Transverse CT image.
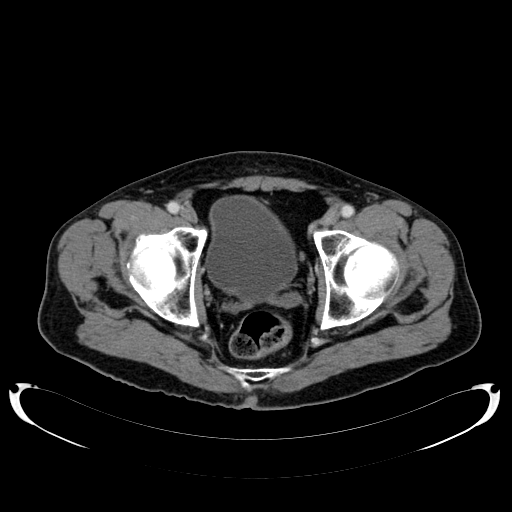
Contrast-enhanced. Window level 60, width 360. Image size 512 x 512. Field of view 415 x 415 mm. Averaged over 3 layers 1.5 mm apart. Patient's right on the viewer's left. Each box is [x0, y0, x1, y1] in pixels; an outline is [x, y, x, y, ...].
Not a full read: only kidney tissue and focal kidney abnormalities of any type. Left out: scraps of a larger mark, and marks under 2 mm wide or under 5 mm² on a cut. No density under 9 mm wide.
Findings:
This slice is roughly 17 cm below the level of the kidneys and shows no kidney.